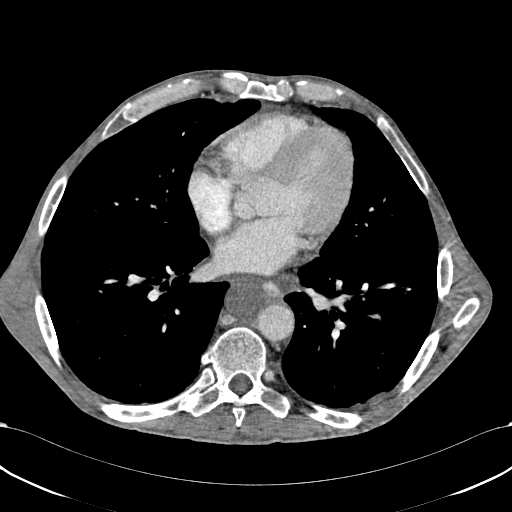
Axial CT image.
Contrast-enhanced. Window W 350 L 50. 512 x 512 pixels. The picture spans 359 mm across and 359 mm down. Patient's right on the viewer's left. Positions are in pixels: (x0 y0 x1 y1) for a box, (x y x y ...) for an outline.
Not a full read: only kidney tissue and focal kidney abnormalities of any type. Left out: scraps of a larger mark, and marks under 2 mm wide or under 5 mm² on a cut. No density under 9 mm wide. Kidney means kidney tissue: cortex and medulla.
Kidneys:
The slice lies above the level of the kidney, by roughly 14 cm; no kidney tissue is cut.